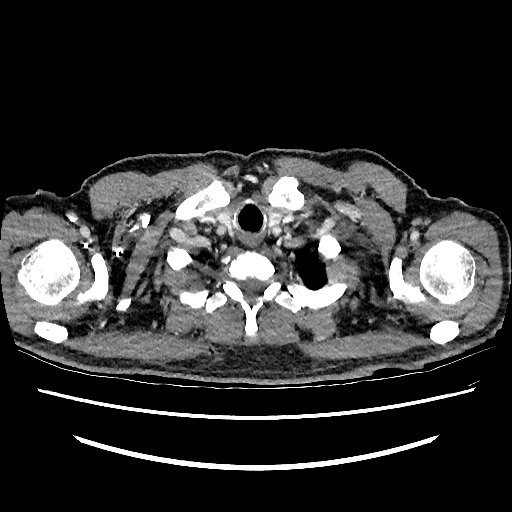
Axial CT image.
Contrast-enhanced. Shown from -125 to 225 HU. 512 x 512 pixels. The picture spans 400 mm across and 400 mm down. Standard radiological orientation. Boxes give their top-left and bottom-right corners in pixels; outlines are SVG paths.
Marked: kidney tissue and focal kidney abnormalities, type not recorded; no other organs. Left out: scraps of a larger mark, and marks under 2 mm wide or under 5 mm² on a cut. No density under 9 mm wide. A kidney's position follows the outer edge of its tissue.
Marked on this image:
This slice is about 23 cm above the level of the kidneys and shows no kidney.